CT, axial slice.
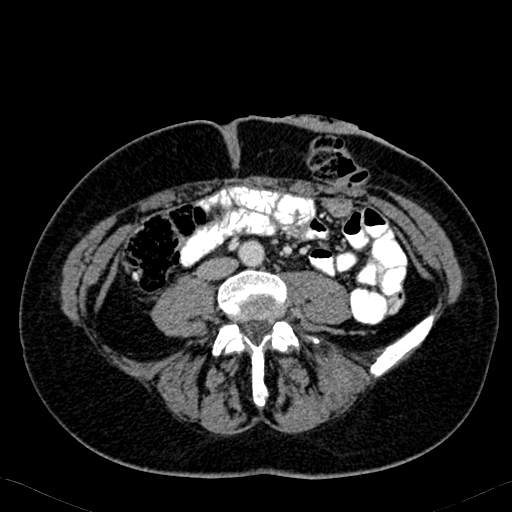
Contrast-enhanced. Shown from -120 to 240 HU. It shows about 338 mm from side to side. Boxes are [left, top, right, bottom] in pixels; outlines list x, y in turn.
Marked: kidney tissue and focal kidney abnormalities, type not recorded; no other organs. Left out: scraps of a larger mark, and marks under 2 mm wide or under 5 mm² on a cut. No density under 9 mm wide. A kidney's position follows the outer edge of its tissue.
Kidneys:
This slice is less than 3 cm below the level of the kidneys and shows no kidney.